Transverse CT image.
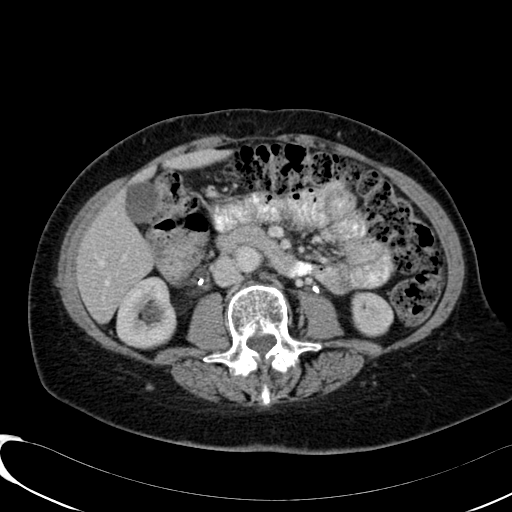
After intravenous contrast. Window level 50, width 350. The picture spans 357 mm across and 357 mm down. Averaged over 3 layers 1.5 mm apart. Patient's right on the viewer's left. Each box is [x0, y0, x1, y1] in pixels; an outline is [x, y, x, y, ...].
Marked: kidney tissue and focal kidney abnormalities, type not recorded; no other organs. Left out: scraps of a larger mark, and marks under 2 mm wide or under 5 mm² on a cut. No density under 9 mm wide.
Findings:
Right kidney tissue: [115, 275, 178, 349]. Left kidney [351, 291, 396, 338], at the level of its lower third.
No abnormality is recorded in either kidney on this cut.